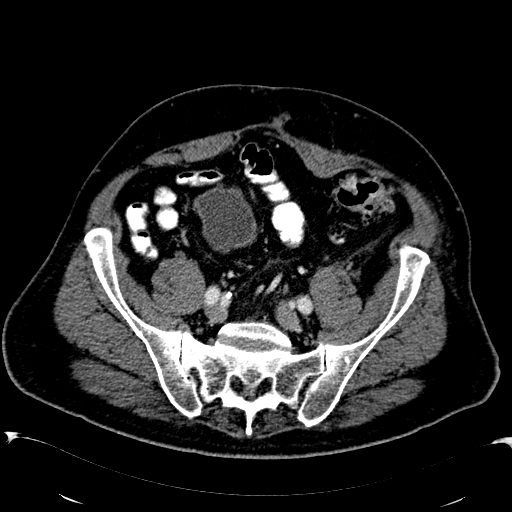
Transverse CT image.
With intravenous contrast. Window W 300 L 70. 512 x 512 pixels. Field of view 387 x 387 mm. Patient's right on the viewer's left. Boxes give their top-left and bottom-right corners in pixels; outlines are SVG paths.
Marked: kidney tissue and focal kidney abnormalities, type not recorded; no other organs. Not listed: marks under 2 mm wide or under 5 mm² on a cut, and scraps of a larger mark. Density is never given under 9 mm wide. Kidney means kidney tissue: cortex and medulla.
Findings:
No kidney is on this slice, which lies about 9 cm below the level of the kidneys.